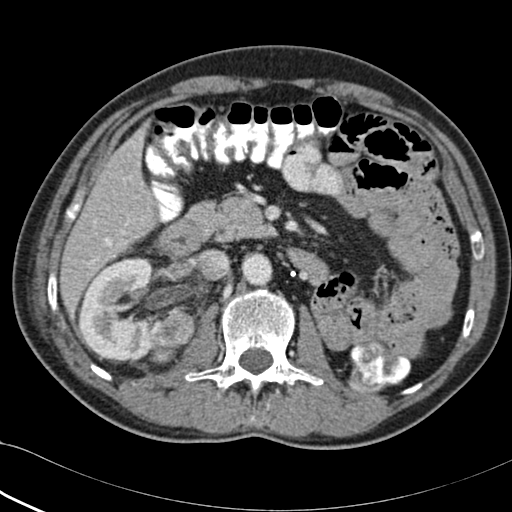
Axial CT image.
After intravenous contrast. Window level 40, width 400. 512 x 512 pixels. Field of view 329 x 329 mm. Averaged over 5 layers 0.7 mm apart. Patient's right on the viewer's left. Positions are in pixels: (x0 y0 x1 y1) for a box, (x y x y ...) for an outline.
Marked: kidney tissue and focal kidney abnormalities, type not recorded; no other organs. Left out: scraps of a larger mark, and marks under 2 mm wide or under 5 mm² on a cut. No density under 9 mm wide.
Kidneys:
Right kidney tissue: outline (125 259 146 259 148 263 151 265 151 276 149 277 148 286 143 292 142 296 130 296 128 294 126 294 122 297 116 298 111 303 111 311 117 318 128 323 147 322 151 324 153 328 155 328 162 322 162 326 157 332 157 337 163 345 167 345 168 347 174 347 173 355 169 359 156 359 154 357 155 350 152 348 150 350 149 354 145 355 146 356 140 356 135 360 110 359 108 357 96 354 98 352 93 350 89 346 80 331 81 307 83 305 83 299 85 301 85 300 90 284 107 267 120 260), at the level of its middle third. The left kidney is absent.
The right kidney has a focal lesion of 26 by 21 mm, medial part, at (156 311 195 348); mean about 75 HU, close to the kidney tissue beside it (about 80 HU).